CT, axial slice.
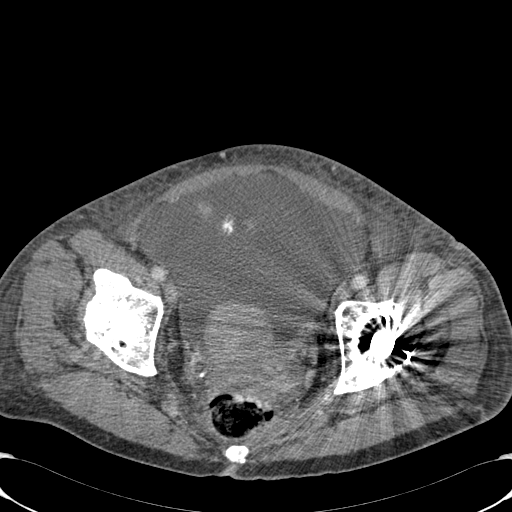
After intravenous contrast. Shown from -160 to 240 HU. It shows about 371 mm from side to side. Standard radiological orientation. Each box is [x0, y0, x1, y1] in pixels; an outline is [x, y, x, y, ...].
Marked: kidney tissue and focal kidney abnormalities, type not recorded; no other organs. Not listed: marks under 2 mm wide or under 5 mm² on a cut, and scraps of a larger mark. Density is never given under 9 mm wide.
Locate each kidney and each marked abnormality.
No kidney is on this slice, which lies roughly 13 cm below the level of the kidneys.